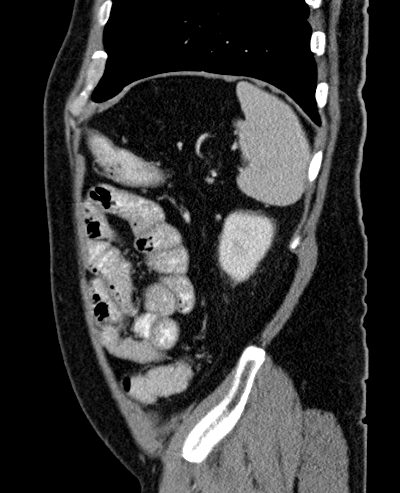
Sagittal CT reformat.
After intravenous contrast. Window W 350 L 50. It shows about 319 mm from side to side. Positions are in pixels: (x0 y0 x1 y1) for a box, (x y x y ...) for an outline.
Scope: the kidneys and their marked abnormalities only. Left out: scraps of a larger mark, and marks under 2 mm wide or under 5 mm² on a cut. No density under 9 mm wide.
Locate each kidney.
The left renal parenchyma is at (217 211 276 284).
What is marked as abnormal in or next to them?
No focal abnormality is marked in the left kidney on this image.